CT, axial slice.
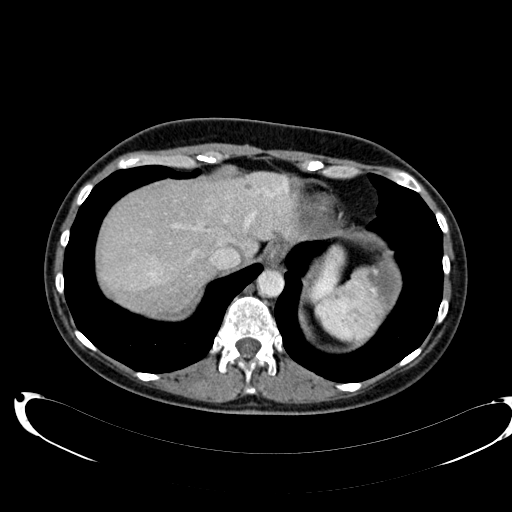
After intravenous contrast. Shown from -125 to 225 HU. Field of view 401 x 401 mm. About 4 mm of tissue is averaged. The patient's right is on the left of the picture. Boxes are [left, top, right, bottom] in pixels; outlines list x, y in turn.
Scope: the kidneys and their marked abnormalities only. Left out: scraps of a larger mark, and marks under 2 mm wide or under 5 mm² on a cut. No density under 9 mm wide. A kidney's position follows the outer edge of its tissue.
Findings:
This slice is about 3 cm above the level of the kidneys and shows no kidney.